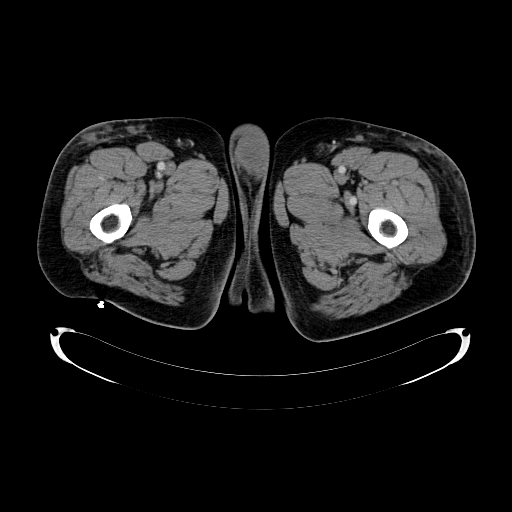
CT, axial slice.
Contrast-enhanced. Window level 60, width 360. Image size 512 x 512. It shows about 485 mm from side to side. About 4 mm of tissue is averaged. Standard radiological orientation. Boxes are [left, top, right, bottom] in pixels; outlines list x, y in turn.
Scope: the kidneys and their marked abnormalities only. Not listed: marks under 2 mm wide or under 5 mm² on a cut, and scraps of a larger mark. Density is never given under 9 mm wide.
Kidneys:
This slice is roughly 26 cm below the level of the kidneys and shows no kidney.